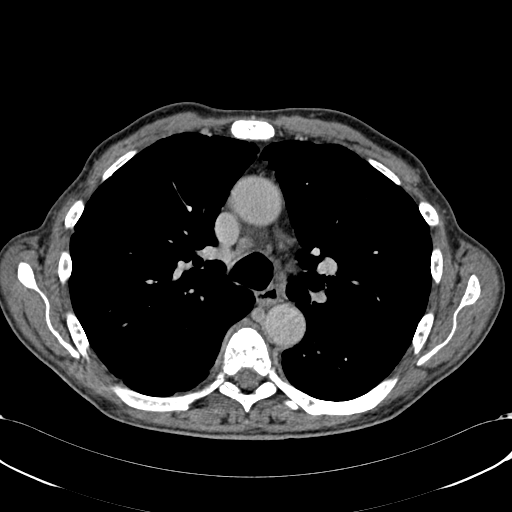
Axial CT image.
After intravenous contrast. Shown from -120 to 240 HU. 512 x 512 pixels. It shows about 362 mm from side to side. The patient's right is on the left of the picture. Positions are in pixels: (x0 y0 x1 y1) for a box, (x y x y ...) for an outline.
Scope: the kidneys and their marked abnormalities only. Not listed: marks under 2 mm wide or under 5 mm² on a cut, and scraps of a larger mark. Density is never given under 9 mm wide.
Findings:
This slice is roughly 18 cm above the level of the kidneys and shows no kidney.